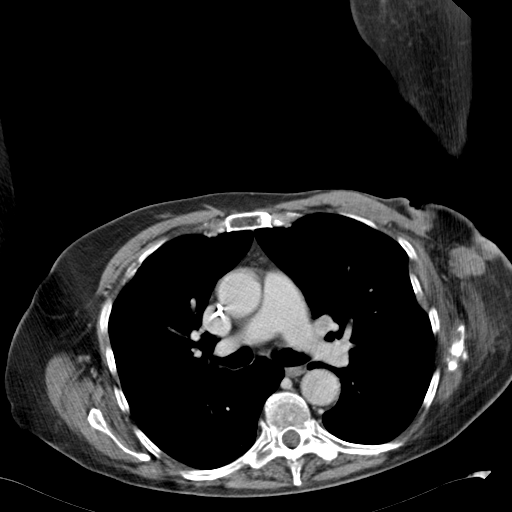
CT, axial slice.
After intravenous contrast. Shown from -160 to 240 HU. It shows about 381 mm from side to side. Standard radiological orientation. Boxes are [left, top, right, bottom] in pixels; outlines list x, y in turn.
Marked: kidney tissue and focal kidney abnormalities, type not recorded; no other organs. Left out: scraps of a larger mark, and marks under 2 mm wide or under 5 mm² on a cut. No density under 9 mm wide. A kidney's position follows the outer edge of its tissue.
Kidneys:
The slice lies above the level of the kidneys, by roughly 12 cm; no kidney tissue is cut.